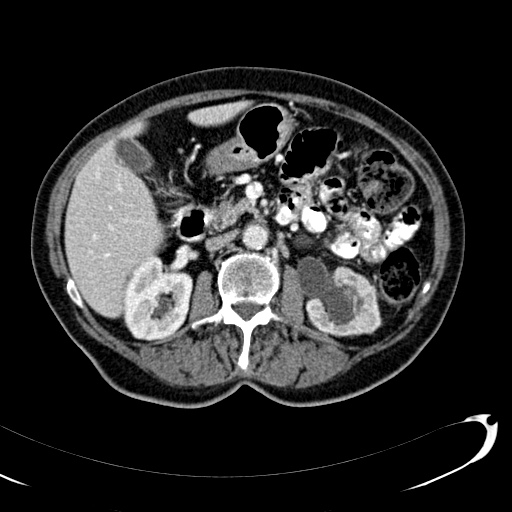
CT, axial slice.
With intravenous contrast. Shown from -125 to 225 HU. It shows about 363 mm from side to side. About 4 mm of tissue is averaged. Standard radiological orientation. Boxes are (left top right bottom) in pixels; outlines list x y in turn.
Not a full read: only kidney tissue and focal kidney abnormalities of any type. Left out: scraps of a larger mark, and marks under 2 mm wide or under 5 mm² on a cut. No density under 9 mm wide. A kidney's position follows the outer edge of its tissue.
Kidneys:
Right kidney tissue: outline (151 257 157 257 161 260 163 274 168 275 172 272 181 272 182 274 189 275 192 278 193 282 191 297 189 301 188 315 186 316 181 327 172 336 166 337 164 340 137 339 128 329 126 323 126 291 128 282 130 281 135 269 139 267 142 262 146 261 148 258). Left kidney tissue: outline (340 267 350 268 352 271 364 276 370 281 372 285 374 285 377 288 379 314 381 315 381 326 372 333 358 334 357 336 334 336 333 334 324 333 323 331 316 329 310 322 306 310 306 303 309 299 320 299 324 309 329 313 330 318 337 323 347 322 350 319 351 315 353 314 353 309 357 310 360 308 361 300 356 292 352 289 343 290 337 288 334 285 334 271).
[{"finding": "lesion", "kidney": "right", "notes": "seen only at its margin on this cut", "location": "(142 299 150 305)"}]
The left kidney shows no marked lesion here.